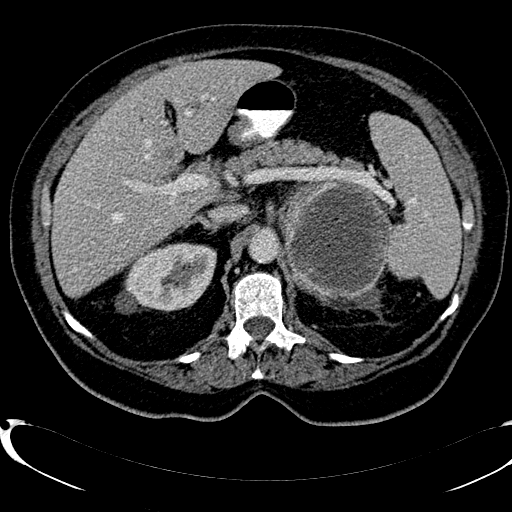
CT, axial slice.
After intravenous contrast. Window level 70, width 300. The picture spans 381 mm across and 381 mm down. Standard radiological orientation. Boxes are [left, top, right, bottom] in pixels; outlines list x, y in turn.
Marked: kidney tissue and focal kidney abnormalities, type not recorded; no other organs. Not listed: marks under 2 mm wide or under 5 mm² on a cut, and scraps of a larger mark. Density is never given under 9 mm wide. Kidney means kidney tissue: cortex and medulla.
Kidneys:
Right kidney tissue: outline [177, 243, 188, 243, 189, 245, 206, 246, 209, 249, 216, 251, 217, 261, 210, 284, 208, 285, 202, 296, 194, 304, 186, 306, 185, 308, 180, 308, 177, 310, 146, 308, 145, 306, 141, 305, 141, 303, 133, 294, 126, 290, 126, 278, 128, 277, 129, 271, 132, 269, 134, 263, 138, 259, 150, 254, 152, 251, 164, 249, 165, 247, 176, 245], cut through its upper third. No left kidney tissue is outlined on this cut, only the mass.
17 mm lesion of the right kidney, posterolateral part, at [113, 290, 138, 315]; mean about 25 HU, darker than the nearby kidney tissue (about 120 HU).
Mass next to the left kidney, 88 mm, outline [325, 181, 344, 182, 368, 195, 378, 207, 387, 225, 385, 249, 376, 277, 370, 284, 360, 290, 350, 295, 339, 298, 322, 298, 318, 296, 296, 272, 291, 262, 286, 246, 286, 225, 288, 219, 288, 212, 296, 196, 304, 188]; more likely arising from the adrenal gland than from the kidney; average density 30 HU.